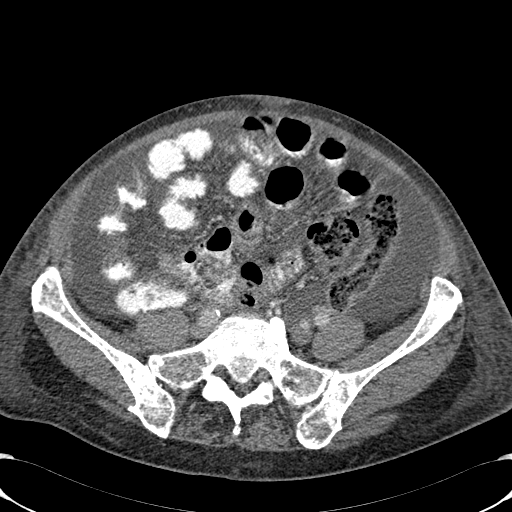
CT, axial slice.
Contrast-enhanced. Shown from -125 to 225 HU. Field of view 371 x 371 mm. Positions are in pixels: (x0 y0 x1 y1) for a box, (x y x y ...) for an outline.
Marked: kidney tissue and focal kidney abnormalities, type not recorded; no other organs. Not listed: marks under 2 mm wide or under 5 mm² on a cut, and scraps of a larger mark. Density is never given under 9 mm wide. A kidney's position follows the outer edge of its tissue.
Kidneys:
The slice lies below the level of the kidneys, by roughly 5 cm; no kidney tissue is cut.